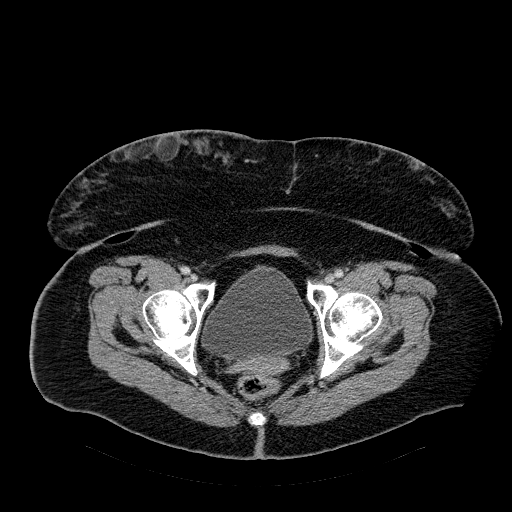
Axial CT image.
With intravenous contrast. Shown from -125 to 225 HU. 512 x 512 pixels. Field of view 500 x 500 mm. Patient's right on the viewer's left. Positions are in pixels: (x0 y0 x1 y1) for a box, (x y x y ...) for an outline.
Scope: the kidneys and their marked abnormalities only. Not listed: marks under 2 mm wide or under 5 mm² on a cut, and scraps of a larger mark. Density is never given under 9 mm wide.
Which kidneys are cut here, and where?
This slice is roughly 21 cm below the level of the kidneys and shows no kidney.
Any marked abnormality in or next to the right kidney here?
No.
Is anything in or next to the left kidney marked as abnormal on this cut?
No.